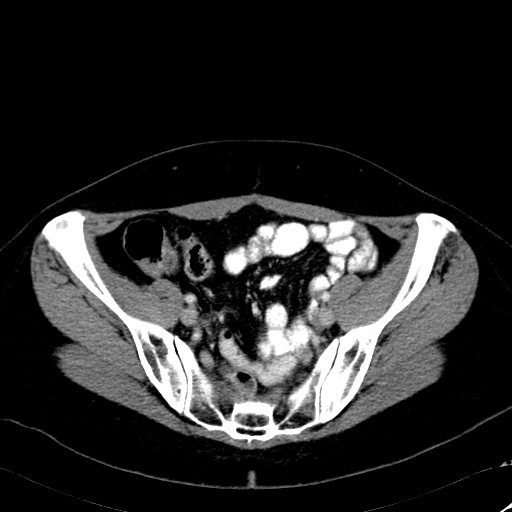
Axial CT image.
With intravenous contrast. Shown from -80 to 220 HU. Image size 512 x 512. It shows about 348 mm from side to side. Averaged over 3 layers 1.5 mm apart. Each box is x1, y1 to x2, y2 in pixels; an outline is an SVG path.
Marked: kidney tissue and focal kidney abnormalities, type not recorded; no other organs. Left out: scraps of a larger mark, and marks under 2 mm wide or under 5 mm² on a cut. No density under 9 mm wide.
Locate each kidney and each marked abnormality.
This slice is roughly 6 cm below the level of the kidneys and shows no kidney.